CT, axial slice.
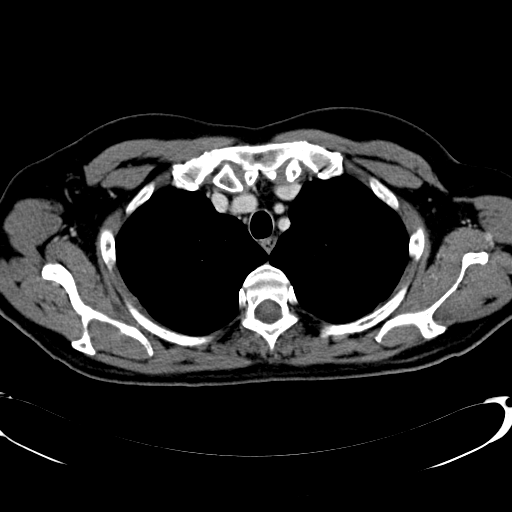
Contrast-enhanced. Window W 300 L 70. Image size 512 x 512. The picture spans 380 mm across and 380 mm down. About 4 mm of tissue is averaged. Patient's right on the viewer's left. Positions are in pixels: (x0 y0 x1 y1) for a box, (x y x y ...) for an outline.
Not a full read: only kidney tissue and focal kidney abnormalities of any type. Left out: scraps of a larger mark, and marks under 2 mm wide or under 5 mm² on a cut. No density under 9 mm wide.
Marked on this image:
No kidney is on this slice, which lies roughly 21 cm above the level of the kidneys.